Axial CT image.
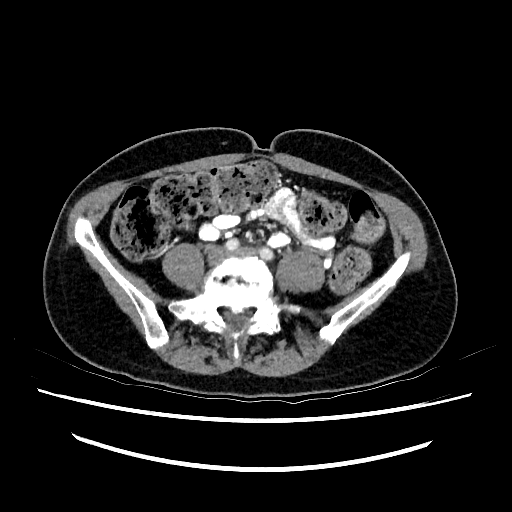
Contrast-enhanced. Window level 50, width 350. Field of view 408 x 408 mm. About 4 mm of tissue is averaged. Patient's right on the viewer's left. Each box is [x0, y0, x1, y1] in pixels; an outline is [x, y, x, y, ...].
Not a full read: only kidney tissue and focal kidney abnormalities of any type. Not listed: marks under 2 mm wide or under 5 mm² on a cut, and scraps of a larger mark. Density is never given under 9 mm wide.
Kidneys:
No kidney is on this slice, which lies roughly 5 cm below the level of the kidneys.